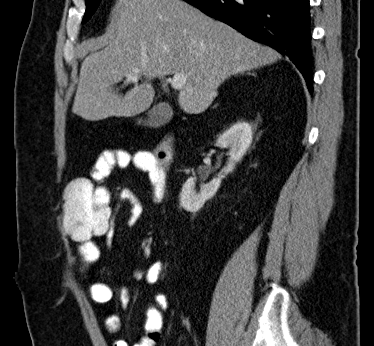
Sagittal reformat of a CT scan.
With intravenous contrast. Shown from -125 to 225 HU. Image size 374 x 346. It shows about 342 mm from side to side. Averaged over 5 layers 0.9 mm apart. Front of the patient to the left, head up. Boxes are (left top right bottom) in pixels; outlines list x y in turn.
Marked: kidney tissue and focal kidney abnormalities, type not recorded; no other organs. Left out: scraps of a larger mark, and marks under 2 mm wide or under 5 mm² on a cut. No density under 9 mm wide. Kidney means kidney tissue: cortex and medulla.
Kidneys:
Right kidney tissue: outline (239 121 248 122 252 126 252 141 248 151 237 163 233 171 224 177 219 186 218 191 204 204 199 211 191 212 186 210 183 208 179 200 180 192 185 181 190 177 196 178 197 181 195 183 195 187 199 191 211 179 223 171 227 165 227 161 229 158 228 152 230 147 218 144 217 139).
No abnormality is recorded in the right kidney on this cut.